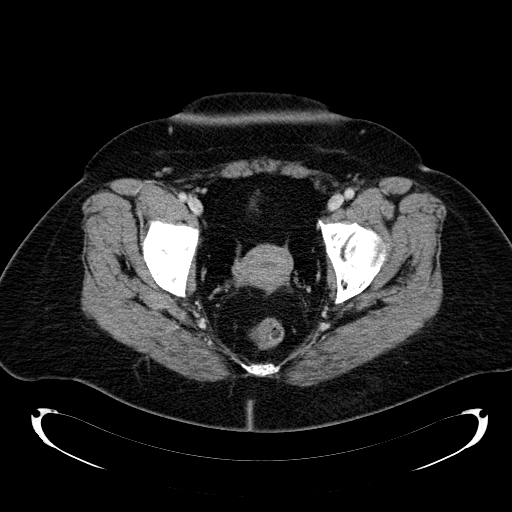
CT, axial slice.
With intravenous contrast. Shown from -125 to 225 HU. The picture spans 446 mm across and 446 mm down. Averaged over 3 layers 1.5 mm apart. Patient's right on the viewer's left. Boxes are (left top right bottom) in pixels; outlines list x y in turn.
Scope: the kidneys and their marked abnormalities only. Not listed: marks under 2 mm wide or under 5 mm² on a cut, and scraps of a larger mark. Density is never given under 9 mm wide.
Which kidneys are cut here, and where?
This slice is about 14 cm below the level of the kidneys and shows no kidney.
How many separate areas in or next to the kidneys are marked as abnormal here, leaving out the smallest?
None.